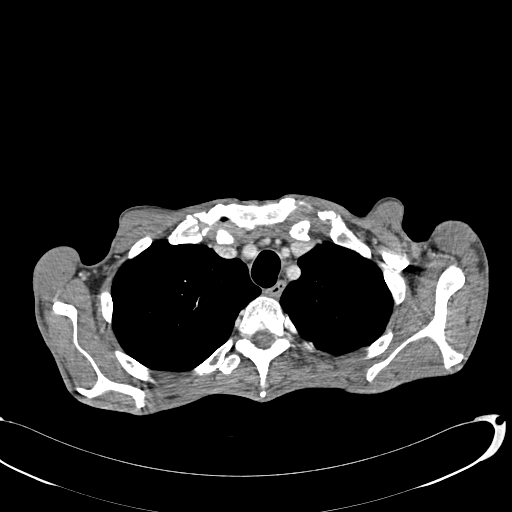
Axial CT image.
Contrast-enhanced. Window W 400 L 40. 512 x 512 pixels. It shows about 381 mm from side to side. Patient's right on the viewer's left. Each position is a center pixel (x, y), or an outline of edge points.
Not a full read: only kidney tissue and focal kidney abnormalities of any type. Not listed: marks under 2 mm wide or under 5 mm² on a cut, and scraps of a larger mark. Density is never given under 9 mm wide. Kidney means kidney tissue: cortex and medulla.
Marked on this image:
No kidney is on this slice, which lies about 28 cm above the level of the kidney.